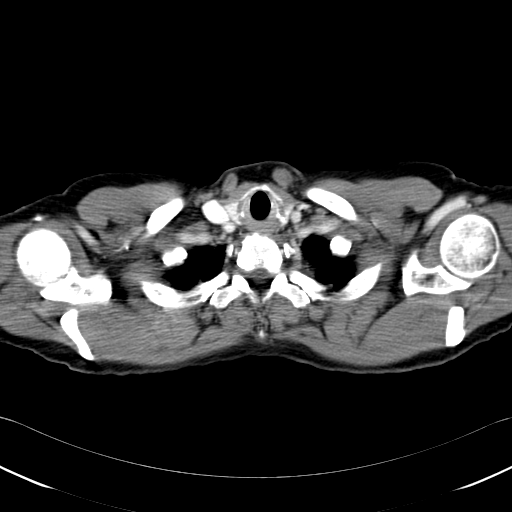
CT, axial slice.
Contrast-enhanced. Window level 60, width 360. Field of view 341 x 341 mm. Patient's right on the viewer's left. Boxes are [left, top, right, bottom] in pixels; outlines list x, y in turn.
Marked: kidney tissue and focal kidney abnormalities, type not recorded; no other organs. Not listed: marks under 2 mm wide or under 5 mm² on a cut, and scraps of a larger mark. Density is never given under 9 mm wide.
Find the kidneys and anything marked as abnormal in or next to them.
The slice lies above the level of the kidneys, by about 22 cm; no kidney tissue is cut.